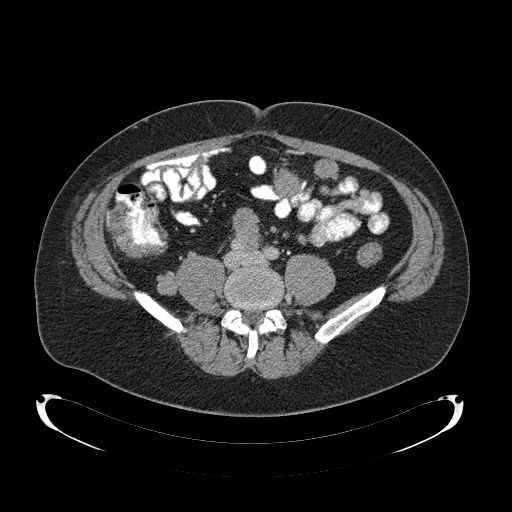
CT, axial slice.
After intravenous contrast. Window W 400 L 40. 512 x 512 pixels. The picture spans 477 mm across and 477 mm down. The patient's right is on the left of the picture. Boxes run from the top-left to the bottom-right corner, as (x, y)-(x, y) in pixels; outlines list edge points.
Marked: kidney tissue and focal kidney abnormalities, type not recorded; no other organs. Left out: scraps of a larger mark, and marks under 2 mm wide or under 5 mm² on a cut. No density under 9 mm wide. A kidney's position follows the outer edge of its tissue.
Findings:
This slice is roughly 6 cm below the level of the kidneys and shows no kidney.